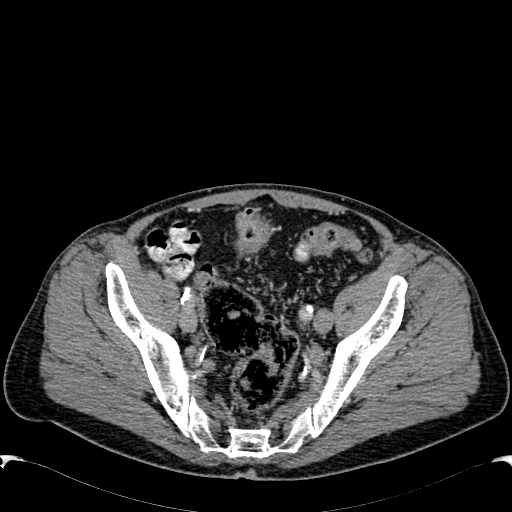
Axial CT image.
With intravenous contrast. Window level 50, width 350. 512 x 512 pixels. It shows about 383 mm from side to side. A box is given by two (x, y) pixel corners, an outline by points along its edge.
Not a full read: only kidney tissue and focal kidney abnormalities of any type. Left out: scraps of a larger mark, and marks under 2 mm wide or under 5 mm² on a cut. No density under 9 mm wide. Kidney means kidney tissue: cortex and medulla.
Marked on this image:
The slice lies below the level of the kidneys, by about 12 cm; no kidney tissue is cut.